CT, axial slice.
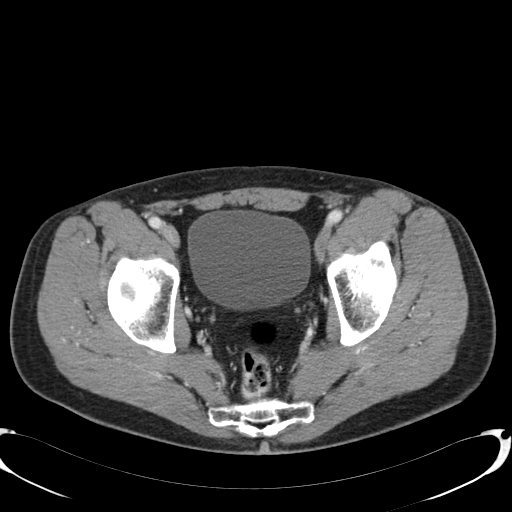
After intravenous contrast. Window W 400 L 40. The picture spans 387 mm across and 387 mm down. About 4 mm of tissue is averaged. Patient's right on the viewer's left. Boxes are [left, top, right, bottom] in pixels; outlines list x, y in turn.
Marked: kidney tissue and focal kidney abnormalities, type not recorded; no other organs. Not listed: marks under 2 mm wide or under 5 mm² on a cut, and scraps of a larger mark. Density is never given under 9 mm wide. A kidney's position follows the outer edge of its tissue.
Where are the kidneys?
The slice lies below the level of the kidney, by about 19 cm; no kidney tissue is cut.
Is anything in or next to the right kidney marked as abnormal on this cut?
No.
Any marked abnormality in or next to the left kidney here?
No.